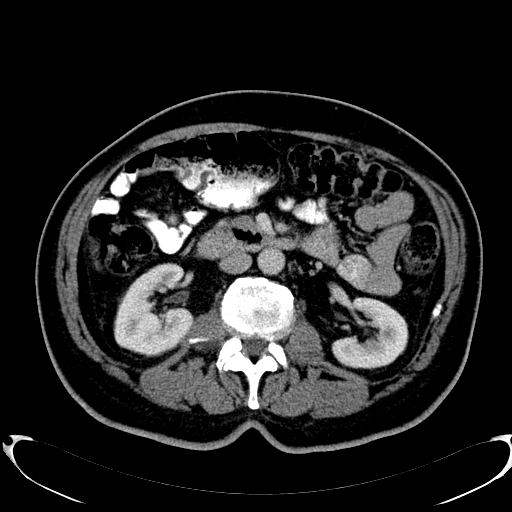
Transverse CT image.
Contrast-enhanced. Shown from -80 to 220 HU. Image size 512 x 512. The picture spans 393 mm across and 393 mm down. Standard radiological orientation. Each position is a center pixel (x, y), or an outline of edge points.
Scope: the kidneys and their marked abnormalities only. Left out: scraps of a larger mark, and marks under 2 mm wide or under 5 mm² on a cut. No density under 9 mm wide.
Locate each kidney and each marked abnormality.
Right kidney tissue: outline (165, 263) (177, 264) (184, 271) (184, 276) (175, 288) (160, 288) (156, 289) (152, 293) (151, 296) (147, 299) (147, 301) (150, 304) (150, 312) (156, 315) (160, 322) (162, 322) (165, 314) (169, 310) (184, 309) (189, 311) (192, 315) (192, 326) (190, 327) (188, 334) (186, 335) (184, 340) (182, 340) (175, 348) (166, 350) (159, 356) (146, 356) (145, 354) (135, 352) (134, 350) (121, 347) (117, 343) (115, 336) (115, 322) (117, 311) (119, 310) (122, 298) (129, 290) (129, 288) (132, 286) (134, 281) (143, 274) (145, 274) (146, 272) (148, 272) (151, 268) (158, 266) (159, 264); the slice crosses its mid portion. Left kidney tissue: outline (356, 298) (371, 298) (372, 300) (383, 302) (384, 304) (396, 310) (405, 320) (406, 326) (408, 327) (408, 341) (406, 342) (406, 347) (395, 360) (386, 366) (374, 367) (373, 369) (367, 369) (366, 367) (347, 366) (337, 360) (334, 351) (332, 350) (332, 345) (335, 341) (344, 339) (345, 337) (356, 337) (359, 343) (364, 344) (377, 336) (378, 329) (373, 326) (373, 323) (369, 318) (367, 318) (361, 311) (354, 307) (353, 301), at the level of its mid portion.
No focal abnormality is marked in either kidney on this image.